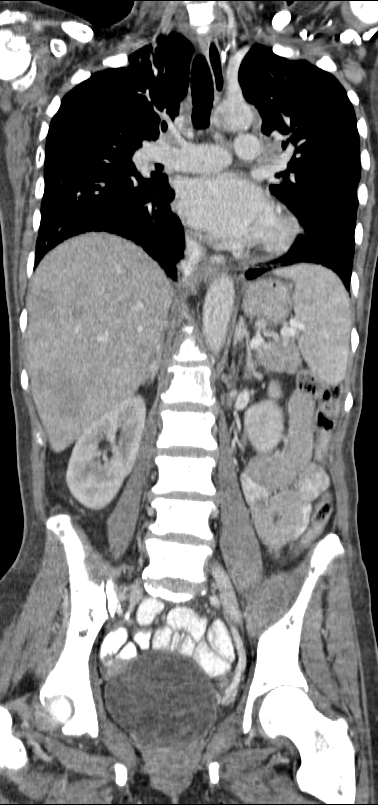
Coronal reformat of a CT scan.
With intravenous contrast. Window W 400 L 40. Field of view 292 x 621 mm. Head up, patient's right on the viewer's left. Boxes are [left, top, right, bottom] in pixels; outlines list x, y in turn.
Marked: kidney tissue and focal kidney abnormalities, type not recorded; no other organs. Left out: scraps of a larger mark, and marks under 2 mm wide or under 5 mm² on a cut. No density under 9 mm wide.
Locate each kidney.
Right kidney [64, 393, 147, 511]. The left renal parenchyma is at [244, 383, 285, 449].
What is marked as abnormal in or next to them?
No abnormality is recorded in either kidney on this cut.